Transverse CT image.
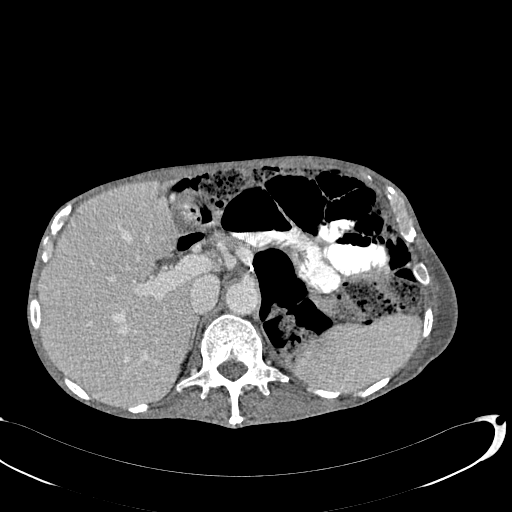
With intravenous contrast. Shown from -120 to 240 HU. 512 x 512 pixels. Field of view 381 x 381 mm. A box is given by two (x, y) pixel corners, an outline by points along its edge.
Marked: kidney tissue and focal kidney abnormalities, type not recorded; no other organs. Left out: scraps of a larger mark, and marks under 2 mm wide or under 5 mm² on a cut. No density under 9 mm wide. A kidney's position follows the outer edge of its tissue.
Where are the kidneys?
The slice lies above the level of the kidney, by roughly 3 cm; no kidney tissue is cut.
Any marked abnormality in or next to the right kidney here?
No.
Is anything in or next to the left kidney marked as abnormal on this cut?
No.